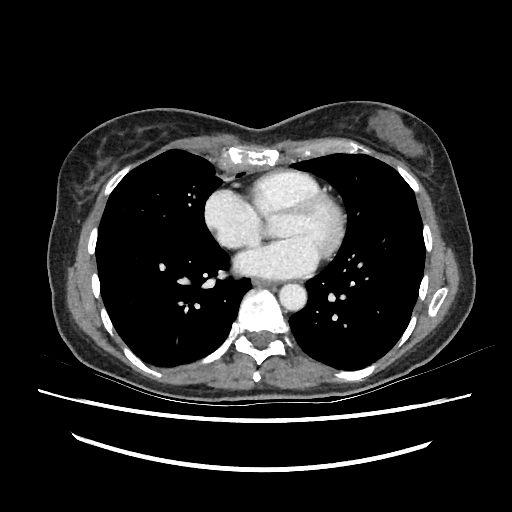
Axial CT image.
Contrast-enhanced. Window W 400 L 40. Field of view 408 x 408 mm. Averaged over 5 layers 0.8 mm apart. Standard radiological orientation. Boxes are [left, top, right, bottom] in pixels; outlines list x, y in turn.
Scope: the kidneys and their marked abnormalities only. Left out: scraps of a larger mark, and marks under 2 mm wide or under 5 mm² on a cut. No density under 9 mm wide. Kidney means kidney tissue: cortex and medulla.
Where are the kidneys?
No kidney is on this slice, which lies roughly 9 cm above the level of the kidneys.
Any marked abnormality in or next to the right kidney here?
No.
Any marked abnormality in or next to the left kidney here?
No.